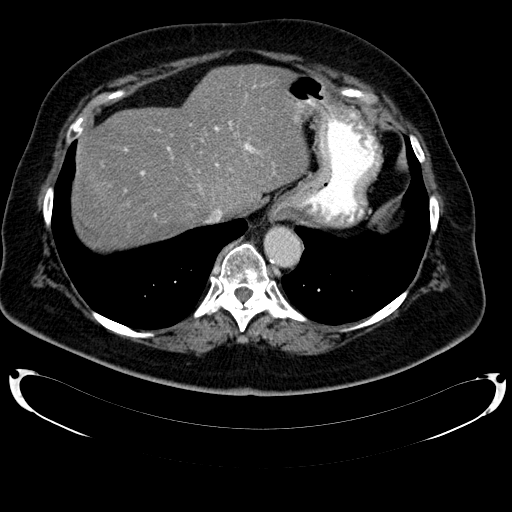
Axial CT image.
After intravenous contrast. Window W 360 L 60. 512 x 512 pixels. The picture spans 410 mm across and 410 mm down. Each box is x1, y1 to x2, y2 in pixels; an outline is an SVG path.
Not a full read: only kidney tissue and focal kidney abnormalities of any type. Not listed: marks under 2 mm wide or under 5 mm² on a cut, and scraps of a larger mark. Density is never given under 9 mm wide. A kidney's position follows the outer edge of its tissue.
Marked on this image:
The slice lies above the level of the kidney, by about 8 cm; no kidney tissue is cut.